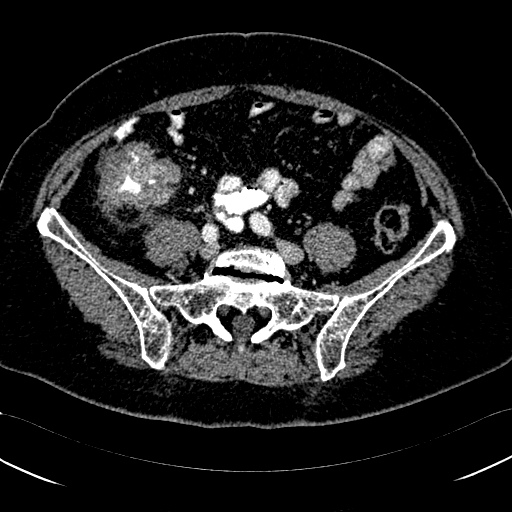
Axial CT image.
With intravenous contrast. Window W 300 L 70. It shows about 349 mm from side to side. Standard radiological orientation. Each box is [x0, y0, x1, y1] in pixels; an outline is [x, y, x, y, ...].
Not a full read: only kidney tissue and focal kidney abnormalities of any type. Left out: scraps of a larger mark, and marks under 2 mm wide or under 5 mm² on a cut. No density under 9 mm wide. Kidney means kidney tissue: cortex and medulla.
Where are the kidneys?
No kidney is on this slice, which lies about 5 cm below the level of the kidneys.
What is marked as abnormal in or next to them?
None.